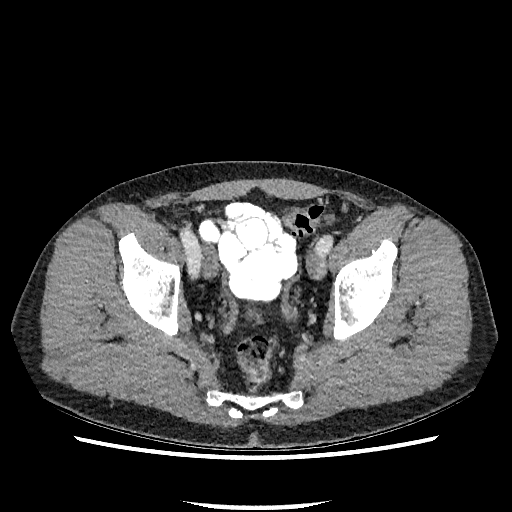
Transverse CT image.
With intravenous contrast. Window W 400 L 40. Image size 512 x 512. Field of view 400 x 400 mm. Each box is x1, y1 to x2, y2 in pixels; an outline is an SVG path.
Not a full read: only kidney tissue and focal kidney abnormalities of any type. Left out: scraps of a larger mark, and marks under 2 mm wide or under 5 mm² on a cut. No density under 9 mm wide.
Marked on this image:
This slice is about 16 cm below the level of the kidneys and shows no kidney.